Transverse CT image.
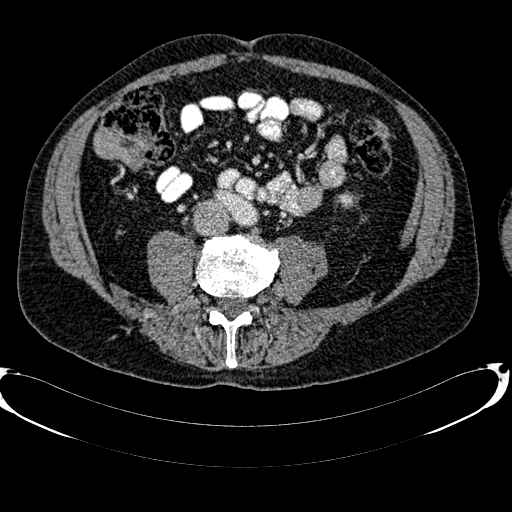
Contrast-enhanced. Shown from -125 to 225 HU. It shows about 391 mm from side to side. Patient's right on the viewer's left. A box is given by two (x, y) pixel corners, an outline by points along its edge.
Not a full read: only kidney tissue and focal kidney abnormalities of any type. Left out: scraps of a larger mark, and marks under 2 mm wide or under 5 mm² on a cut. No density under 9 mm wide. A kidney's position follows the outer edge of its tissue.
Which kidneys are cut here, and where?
The right kidney is not seen on this cut. Left kidney tissue: (336, 192)-(354, 209).
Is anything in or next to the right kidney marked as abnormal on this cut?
No.
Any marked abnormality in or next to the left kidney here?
Yes. Focal lesion of the left kidney, at (352, 197)-(359, 205); only its edge is cut here.